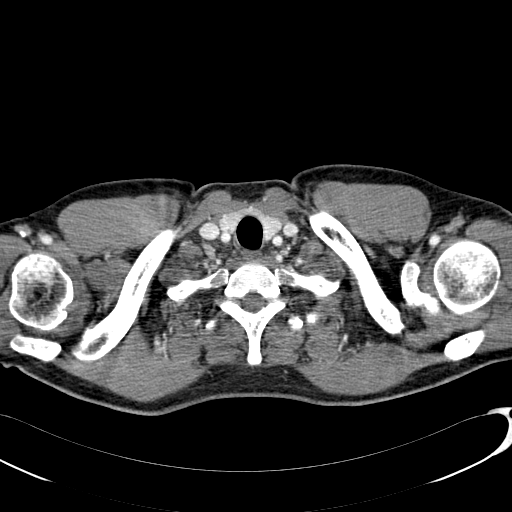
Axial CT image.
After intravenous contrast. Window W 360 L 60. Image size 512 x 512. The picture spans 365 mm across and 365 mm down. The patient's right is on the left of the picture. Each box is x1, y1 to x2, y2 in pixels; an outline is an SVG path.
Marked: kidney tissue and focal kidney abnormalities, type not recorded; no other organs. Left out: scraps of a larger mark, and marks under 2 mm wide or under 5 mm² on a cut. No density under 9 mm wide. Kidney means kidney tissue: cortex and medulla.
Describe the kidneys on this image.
The slice lies above the level of the kidneys, by roughly 28 cm; no kidney tissue is cut.